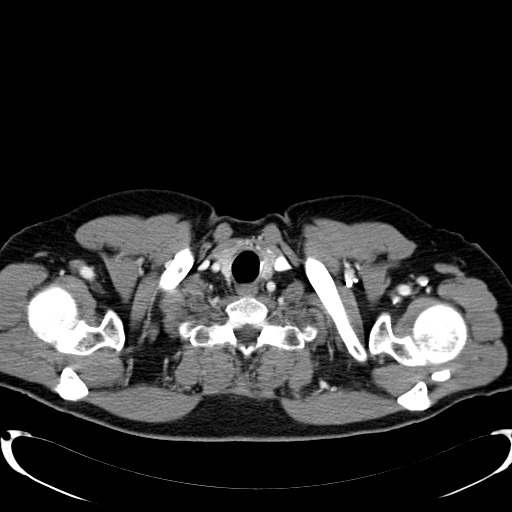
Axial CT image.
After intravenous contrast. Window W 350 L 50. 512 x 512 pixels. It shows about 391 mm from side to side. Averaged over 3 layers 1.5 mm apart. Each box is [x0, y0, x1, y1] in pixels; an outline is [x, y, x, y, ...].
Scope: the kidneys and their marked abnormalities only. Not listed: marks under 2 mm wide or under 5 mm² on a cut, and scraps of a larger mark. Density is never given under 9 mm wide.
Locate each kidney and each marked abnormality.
This slice is about 32 cm above the level of the kidney and shows no kidney.